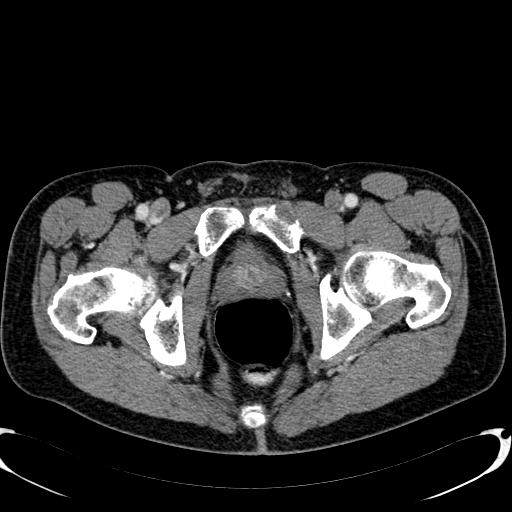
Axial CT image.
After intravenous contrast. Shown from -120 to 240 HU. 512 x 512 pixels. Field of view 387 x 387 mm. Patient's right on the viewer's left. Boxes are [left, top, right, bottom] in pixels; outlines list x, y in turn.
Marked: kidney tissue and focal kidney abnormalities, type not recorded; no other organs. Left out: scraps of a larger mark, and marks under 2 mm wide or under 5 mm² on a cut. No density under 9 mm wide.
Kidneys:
The slice lies below the level of the kidney, by about 24 cm; no kidney tissue is cut.